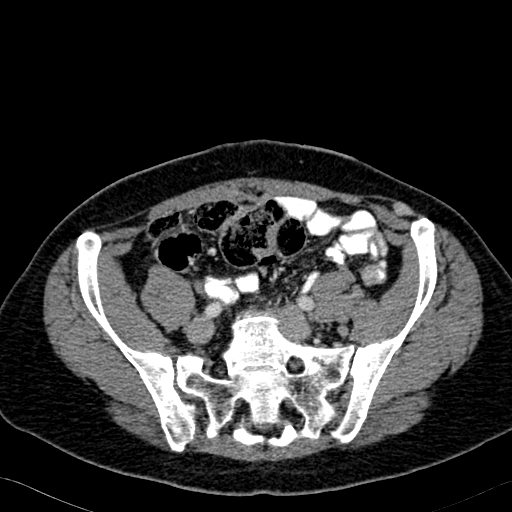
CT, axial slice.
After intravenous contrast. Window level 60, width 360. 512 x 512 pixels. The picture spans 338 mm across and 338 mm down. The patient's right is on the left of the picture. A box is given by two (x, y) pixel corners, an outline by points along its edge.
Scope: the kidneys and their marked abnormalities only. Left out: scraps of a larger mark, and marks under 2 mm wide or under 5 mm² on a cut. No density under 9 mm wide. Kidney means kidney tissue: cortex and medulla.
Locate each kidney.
This slice is about 7 cm below the level of the kidneys and shows no kidney.
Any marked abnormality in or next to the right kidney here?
No.
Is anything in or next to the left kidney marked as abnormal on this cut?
No.